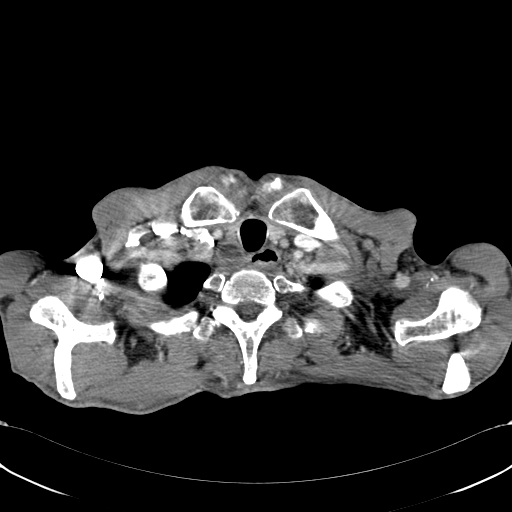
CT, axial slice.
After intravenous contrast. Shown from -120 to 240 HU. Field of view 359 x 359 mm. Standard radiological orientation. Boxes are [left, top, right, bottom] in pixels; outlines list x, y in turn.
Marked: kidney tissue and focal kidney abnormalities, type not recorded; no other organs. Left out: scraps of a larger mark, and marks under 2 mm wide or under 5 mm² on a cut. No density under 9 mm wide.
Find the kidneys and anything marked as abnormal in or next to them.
The slice lies above the level of the kidney, by about 30 cm; no kidney tissue is cut.